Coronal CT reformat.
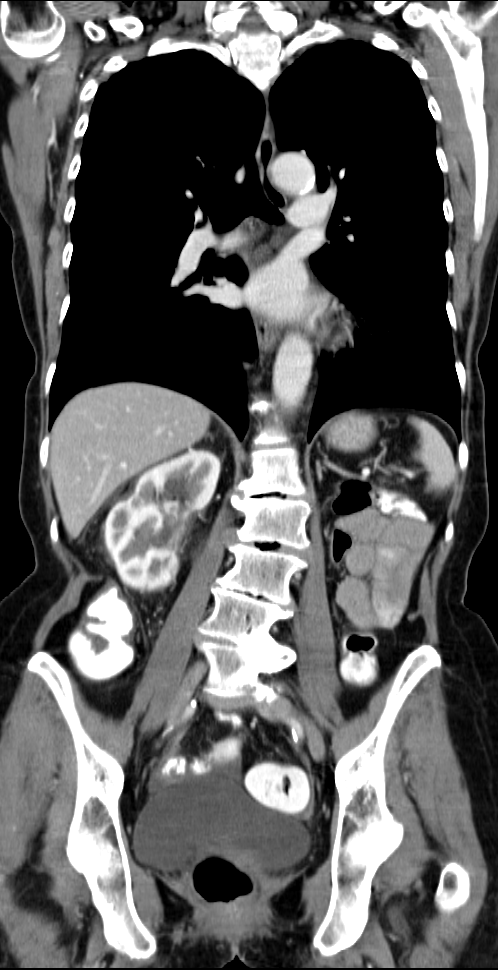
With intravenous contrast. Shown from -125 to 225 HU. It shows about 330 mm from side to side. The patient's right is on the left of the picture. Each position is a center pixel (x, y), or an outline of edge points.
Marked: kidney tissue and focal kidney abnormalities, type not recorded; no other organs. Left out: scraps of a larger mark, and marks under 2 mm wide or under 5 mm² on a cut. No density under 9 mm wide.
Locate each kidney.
Right kidney tissue: outline (195, 450) (205, 450) (214, 453) (220, 463) (220, 473) (212, 498) (204, 511) (199, 512) (197, 514) (197, 525) (192, 529) (191, 535) (189, 537) (185, 537) (182, 540) (181, 546) (177, 549) (175, 555) (179, 565) (178, 570) (167, 586) (155, 591) (142, 591) (136, 588) (126, 586) (120, 578) (113, 555) (106, 542) (106, 519) (113, 507) (122, 501) (132, 497) (135, 481) (144, 473) (155, 466) (169, 460) (175, 459) (184, 453). The left renal fossa holds no kidney.
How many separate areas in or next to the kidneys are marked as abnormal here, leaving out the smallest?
One.
- Abnormality of the right kidney, at center (190, 524); seen only at its margin on this cut.